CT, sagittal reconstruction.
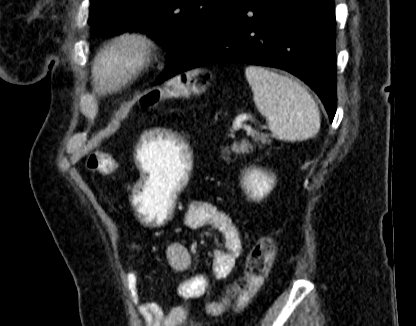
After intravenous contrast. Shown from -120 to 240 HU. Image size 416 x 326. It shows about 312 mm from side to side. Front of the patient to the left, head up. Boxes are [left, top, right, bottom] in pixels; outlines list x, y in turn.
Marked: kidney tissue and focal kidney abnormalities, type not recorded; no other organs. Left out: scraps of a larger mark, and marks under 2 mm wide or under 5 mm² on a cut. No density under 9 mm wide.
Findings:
The left renal parenchyma is at [241, 166, 275, 202].
The left kidney shows no marked abnormality here.